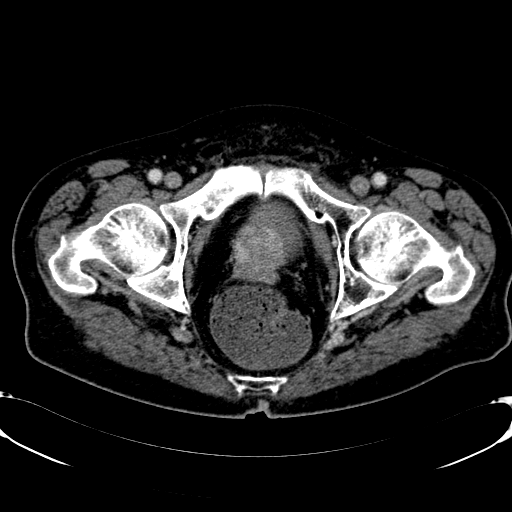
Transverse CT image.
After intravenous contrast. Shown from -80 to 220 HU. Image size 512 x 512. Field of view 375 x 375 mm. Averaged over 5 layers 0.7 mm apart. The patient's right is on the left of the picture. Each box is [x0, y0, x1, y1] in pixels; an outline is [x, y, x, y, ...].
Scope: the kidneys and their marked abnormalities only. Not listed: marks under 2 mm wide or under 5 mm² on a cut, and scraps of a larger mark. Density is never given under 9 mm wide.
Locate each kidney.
This slice is about 18 cm below the level of the kidneys and shows no kidney.
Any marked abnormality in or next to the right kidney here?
No.
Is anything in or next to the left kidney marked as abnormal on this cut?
No.